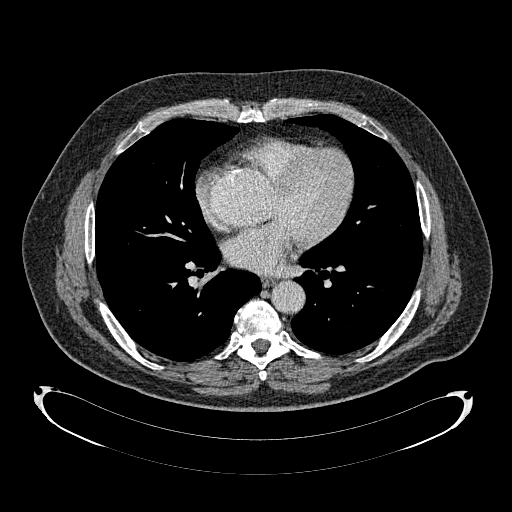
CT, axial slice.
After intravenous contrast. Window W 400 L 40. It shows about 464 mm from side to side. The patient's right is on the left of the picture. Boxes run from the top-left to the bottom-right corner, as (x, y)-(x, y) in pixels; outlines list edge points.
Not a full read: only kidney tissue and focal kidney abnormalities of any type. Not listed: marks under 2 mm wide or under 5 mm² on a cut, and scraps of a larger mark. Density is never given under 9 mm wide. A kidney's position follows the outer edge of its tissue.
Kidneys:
The slice lies above the level of the kidneys, by about 12 cm; no kidney tissue is cut.